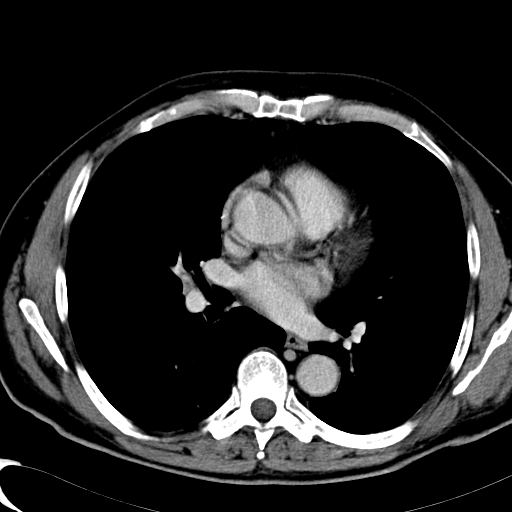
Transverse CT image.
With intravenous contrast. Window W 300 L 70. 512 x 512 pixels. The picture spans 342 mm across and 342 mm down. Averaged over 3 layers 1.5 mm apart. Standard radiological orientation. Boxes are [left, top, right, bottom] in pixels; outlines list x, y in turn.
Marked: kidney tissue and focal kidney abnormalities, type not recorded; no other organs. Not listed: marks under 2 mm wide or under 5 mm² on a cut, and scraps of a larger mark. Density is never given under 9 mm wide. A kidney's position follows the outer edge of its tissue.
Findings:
The slice lies above the level of the kidneys, by about 13 cm; no kidney tissue is cut.